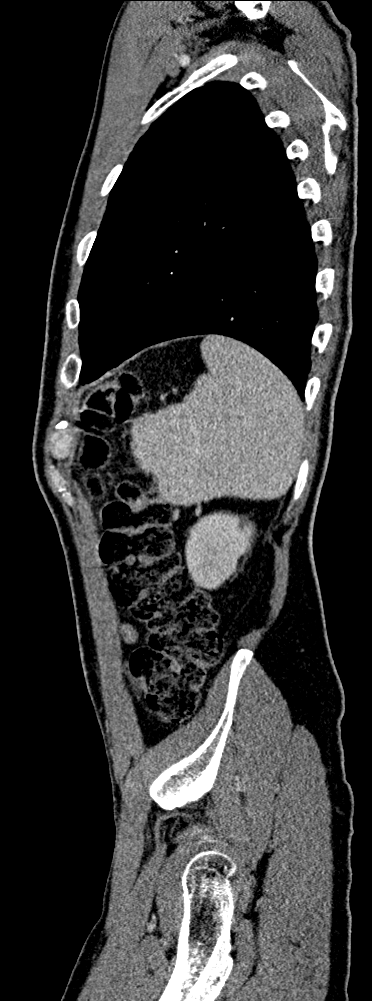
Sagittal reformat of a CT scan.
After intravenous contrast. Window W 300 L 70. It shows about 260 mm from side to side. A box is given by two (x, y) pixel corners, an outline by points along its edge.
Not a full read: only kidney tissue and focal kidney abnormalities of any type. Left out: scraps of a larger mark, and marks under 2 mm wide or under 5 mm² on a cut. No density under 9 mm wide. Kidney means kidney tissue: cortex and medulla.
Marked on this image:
Left kidney tissue: outline (216, 512) (226, 512) (229, 514) (238, 515) (251, 521) (255, 525) (255, 536) (253, 538) (253, 544) (249, 552) (240, 559) (235, 574) (219, 589) (210, 591) (197, 585) (190, 577) (186, 564) (186, 541) (189, 535) (190, 528) (201, 517).
The left kidney shows no marked focal abnormality here.